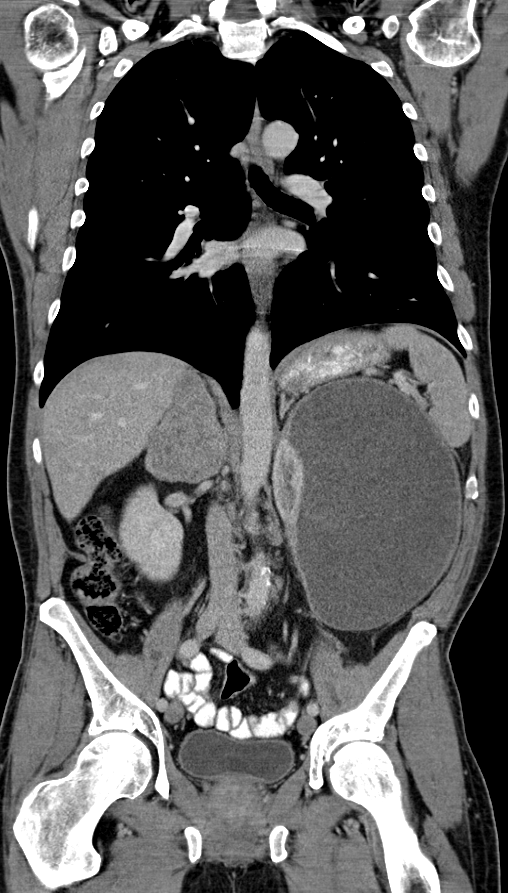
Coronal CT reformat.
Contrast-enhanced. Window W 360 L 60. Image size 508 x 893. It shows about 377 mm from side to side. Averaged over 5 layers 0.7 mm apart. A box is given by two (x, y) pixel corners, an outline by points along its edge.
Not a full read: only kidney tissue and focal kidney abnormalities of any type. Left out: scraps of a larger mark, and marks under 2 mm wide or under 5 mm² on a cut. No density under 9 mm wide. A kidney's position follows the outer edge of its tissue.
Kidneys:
Right kidney tissue: outline (143, 488) (154, 489) (162, 507) (176, 518) (183, 532) (178, 569) (164, 580) (153, 580) (143, 572) (142, 569) (133, 561) (126, 551) (121, 537) (121, 522) (124, 509) (135, 493). Left kidney tissue: outline (283, 433) (286, 433) (297, 452) (304, 472) (302, 490) (299, 498) (296, 517) (296, 526) (299, 539) (298, 553) (301, 563) (301, 569) (305, 575) (305, 578) (302, 580) (299, 579) (294, 568) (287, 548) (286, 525) (276, 505) (272, 482) (274, 457) (280, 445).
189 mm lesion of the left kidney, outline (362, 376) (372, 377) (400, 392) (416, 403) (426, 413) (454, 462) (462, 493) (462, 516) (460, 534) (454, 555) (446, 570) (428, 594) (409, 610) (403, 612) (396, 618) (384, 623) (381, 626) (378, 626) (370, 630) (342, 630) (327, 625) (310, 608) (304, 589) (304, 585) (302, 582) (305, 576) (302, 573) (300, 559) (298, 555) (299, 540) (296, 527) (296, 516) (304, 474) (298, 455) (285, 434) (285, 428) (296, 407) (311, 391) (334, 381); attenuation near 15 HU, close to water in density, lower than the kidney tissue beside it (about 85 HU).
No focal abnormality is marked in the right kidney on this image.